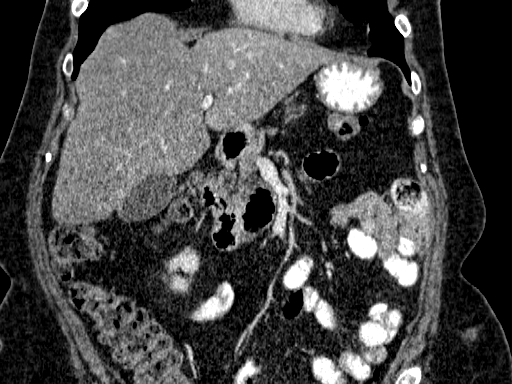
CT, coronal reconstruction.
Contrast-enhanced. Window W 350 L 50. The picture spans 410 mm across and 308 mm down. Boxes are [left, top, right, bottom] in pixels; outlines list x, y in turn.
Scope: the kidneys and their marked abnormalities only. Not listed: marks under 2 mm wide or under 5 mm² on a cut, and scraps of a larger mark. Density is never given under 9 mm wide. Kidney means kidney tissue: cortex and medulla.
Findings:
Right kidney tissue: in two parts, outline [182, 254, 192, 255, 199, 260, 199, 263, 195, 266, 194, 270, 184, 270, 182, 268, 176, 268, 172, 272, 169, 272, 168, 270, 166, 274, 166, 269, 168, 267, 168, 261, 172, 258] and [170, 281, 189, 293]. No left kidney on this image.
No abnormality is recorded in the right kidney on this cut.